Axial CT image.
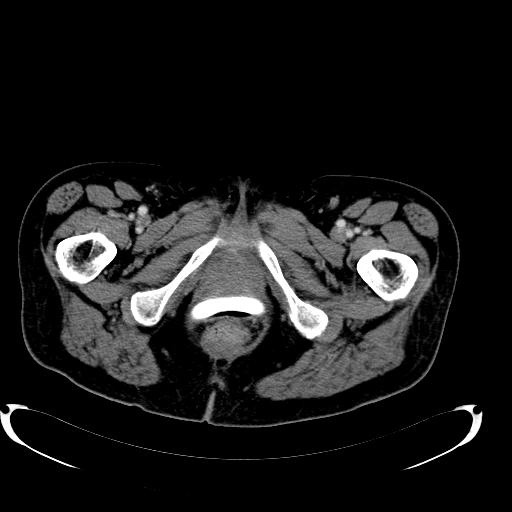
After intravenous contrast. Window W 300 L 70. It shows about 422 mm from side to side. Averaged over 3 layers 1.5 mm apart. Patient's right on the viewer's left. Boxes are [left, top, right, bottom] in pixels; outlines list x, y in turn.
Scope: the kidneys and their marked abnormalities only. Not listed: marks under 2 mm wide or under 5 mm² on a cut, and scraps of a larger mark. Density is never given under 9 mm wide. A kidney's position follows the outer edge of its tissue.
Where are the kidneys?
No kidney is on this slice, which lies roughly 23 cm below the level of the kidneys.
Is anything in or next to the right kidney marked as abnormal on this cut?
No.
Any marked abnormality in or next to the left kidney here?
No.